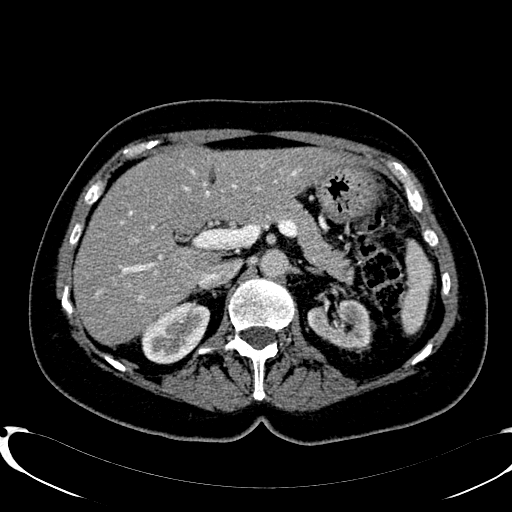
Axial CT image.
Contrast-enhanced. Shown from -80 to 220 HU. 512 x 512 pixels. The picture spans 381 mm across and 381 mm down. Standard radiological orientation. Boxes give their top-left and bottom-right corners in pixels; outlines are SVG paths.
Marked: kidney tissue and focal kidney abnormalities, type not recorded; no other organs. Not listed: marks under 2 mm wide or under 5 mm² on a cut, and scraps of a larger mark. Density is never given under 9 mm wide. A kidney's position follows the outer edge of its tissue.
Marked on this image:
The right renal parenchyma is at x1=140 y1=302 x2=212 y2=366, cut through its upper third. The left renal parenchyma is at x1=305 y1=298 x2=373 y2=351.
No focal abnormality is marked in either kidney on this image.